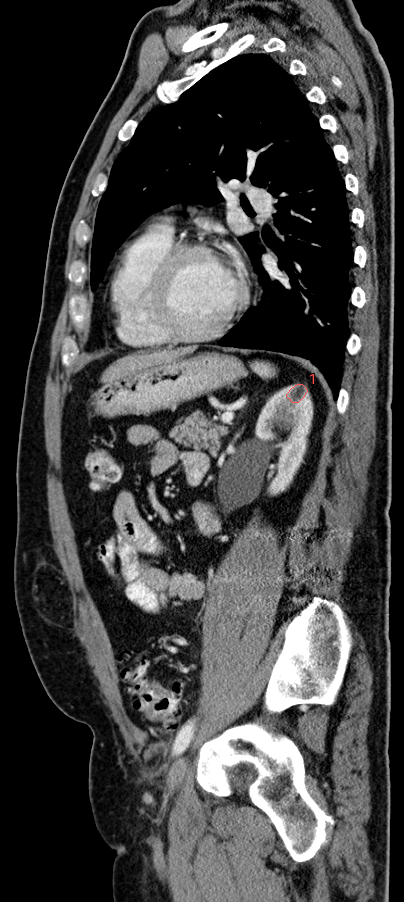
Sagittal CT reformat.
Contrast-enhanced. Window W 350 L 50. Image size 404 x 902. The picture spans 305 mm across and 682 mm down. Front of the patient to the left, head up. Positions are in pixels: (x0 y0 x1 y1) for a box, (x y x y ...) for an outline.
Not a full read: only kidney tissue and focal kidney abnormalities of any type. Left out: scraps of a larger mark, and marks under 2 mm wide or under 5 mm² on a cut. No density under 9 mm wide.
Left kidney tissue: outline (296 384 298 385 289 394 288 396 294 401 297 401 302 397 305 391 308 390 312 401 313 416 307 438 304 457 298 471 291 485 283 492 274 494 270 490 271 483 275 478 282 448 288 437 289 430 285 424 280 423 275 427 273 431 274 438 272 440 262 440 256 434 256 425 260 413 268 400 280 390).
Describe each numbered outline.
1. Focal lesion of the left kidney, upper pole, 14 mm, mean about -10 HU, hypodense to the adjacent parenchyma (110 HU).